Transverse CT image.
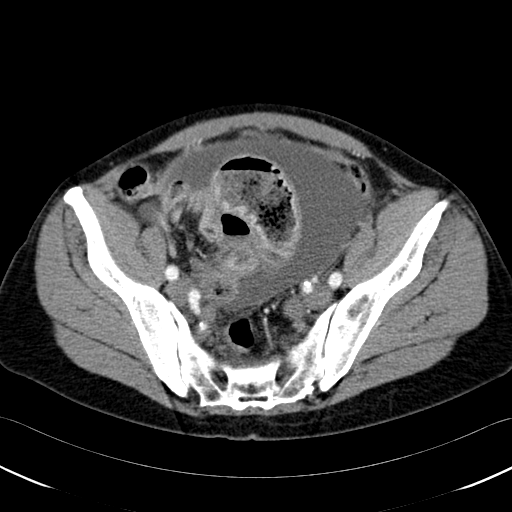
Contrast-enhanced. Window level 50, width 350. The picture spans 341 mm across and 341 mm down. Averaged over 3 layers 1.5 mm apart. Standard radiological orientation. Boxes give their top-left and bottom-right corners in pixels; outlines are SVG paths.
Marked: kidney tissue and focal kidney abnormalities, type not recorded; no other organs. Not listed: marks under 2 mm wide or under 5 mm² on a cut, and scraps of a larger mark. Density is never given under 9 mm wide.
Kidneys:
This slice is roughly 12 cm below the level of the kidneys and shows no kidney.